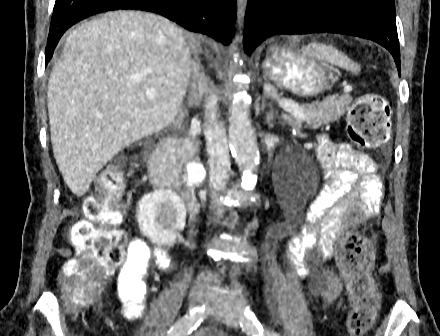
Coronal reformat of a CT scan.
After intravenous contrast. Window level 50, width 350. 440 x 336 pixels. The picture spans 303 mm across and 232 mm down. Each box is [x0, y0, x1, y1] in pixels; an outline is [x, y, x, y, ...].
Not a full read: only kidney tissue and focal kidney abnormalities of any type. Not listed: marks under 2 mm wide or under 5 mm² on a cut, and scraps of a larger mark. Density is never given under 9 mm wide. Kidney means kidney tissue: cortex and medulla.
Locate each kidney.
Right kidney [136, 186, 188, 245]. No left kidney on this image.
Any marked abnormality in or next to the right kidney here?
No. No focal abnormality is recorded in the right kidney on this cut.
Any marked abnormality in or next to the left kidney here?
No.